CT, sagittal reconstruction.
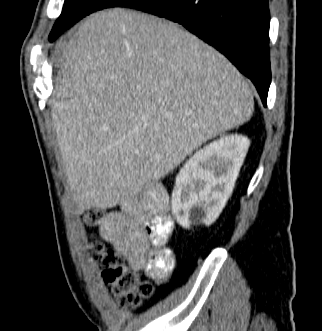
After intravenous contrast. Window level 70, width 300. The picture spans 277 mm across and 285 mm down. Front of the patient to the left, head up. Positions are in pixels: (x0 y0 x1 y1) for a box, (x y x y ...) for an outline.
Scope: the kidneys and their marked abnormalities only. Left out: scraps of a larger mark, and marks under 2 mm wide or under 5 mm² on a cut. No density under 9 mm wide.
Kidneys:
Right kidney tissue: outline (227 134 242 134 244 136 247 136 250 140 250 146 247 151 246 158 243 161 234 189 229 199 214 223 208 226 201 226 205 218 205 214 200 207 194 207 189 212 191 221 194 223 194 226 191 228 184 228 182 226 179 226 174 217 171 215 170 211 172 189 174 187 175 178 178 171 185 163 185 161 193 153 195 153 197 150 205 146 207 143 215 139 218 139 220 136 225 136).
[{"finding": "focal lesion", "kidney": "right", "site": "lower pole", "size": "16 mm", "density": "average density 20 HU, darker than the nearby kidney tissue (about 120 HU)", "location": "(188 206 206 227)"}]